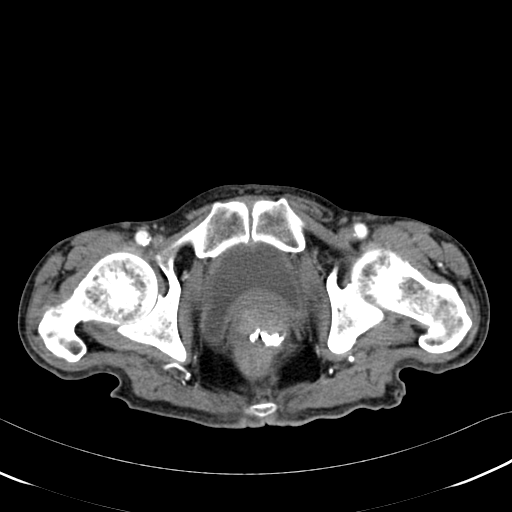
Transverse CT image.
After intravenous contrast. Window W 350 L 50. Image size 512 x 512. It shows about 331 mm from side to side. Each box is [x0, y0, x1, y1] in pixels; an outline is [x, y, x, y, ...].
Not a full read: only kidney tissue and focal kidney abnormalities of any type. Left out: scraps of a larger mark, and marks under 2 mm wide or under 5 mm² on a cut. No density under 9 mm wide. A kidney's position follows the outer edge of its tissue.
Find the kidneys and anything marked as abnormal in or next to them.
This slice is about 20 cm below the level of the kidneys and shows no kidney.